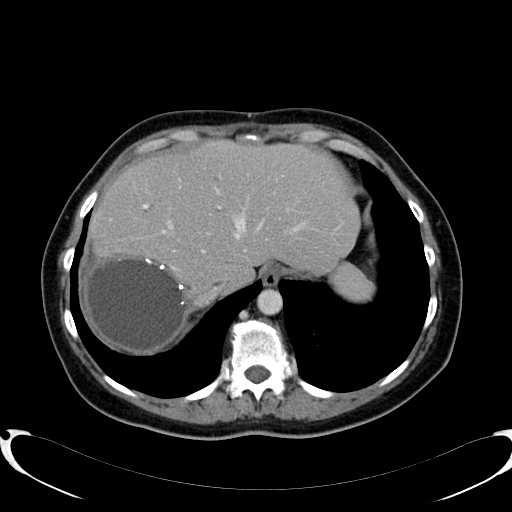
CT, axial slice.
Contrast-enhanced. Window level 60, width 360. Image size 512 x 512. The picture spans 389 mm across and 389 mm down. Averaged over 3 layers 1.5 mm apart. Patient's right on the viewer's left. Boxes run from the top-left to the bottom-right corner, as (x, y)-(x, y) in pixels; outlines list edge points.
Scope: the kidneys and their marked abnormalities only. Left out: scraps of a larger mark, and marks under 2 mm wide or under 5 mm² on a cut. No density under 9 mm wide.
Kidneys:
No kidney is on this slice, which lies about 3 cm above the level of the kidneys.